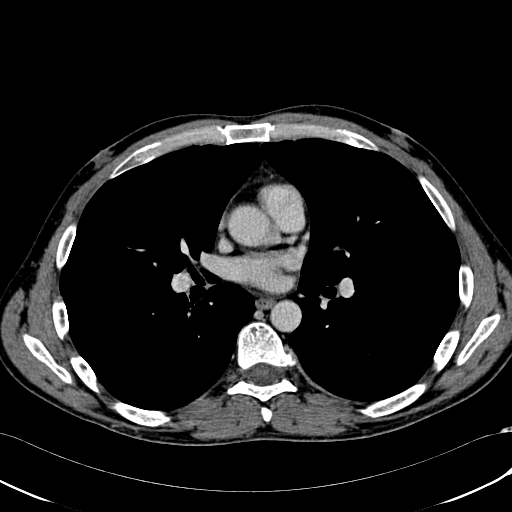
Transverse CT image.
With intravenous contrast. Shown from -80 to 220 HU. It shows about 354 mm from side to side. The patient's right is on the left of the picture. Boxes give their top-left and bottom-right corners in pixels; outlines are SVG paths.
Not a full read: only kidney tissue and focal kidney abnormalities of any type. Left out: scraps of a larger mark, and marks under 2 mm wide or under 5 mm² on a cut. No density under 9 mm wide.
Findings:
The slice lies above the level of the kidneys, by roughly 15 cm; no kidney tissue is cut.